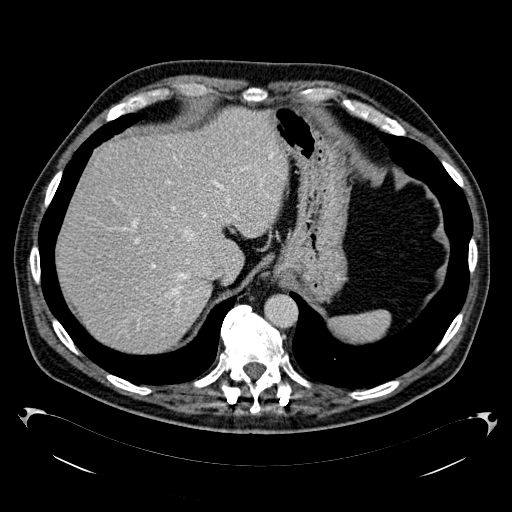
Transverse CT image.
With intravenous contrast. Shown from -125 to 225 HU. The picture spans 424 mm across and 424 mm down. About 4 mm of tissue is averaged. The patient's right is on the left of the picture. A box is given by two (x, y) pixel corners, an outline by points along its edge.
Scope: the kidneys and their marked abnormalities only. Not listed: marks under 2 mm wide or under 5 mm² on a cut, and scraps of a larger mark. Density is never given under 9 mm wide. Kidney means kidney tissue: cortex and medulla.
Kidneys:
The slice lies above the level of the kidney, by roughly 4 cm; no kidney tissue is cut.